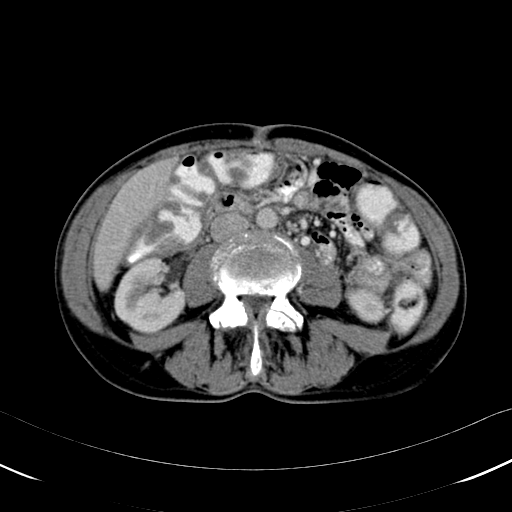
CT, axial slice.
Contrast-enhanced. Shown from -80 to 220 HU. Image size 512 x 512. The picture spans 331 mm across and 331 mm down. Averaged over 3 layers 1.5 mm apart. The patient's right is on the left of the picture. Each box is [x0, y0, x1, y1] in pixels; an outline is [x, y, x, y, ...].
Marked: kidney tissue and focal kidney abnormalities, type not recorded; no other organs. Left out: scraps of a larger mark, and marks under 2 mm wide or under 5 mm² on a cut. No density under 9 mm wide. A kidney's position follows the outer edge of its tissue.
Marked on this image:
Right kidney tissue: [112, 257, 186, 333], cut through its interpolar region. Left kidney tissue: [344, 287, 386, 325], cut through its lower pole.
No lesion is recorded in the left kidney on this cut.